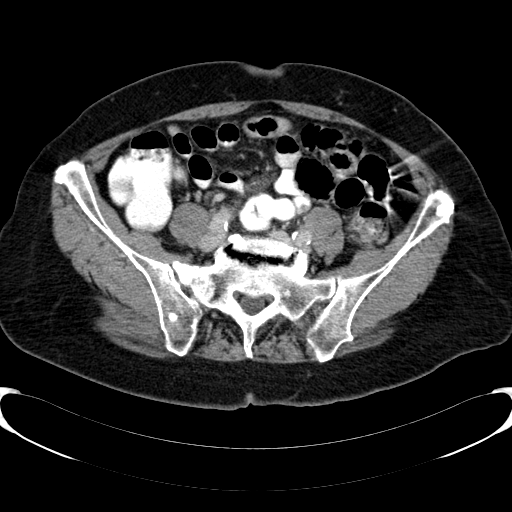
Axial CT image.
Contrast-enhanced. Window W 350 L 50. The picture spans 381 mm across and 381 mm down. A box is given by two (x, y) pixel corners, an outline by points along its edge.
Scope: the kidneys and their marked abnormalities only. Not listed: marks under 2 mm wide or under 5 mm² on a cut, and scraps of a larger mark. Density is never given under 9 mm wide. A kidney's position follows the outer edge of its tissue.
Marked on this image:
This slice is roughly 3 cm below the level of the kidneys and shows no kidney.